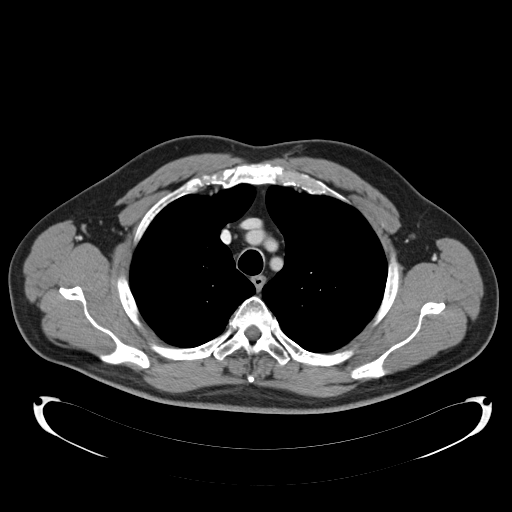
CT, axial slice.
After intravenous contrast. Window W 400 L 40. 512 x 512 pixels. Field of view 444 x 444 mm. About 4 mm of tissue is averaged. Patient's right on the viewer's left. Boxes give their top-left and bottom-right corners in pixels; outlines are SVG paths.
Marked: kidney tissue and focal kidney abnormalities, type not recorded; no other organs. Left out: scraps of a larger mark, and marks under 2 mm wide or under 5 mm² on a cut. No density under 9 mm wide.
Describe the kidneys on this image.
The slice lies above the level of the kidneys, by about 24 cm; no kidney tissue is cut.